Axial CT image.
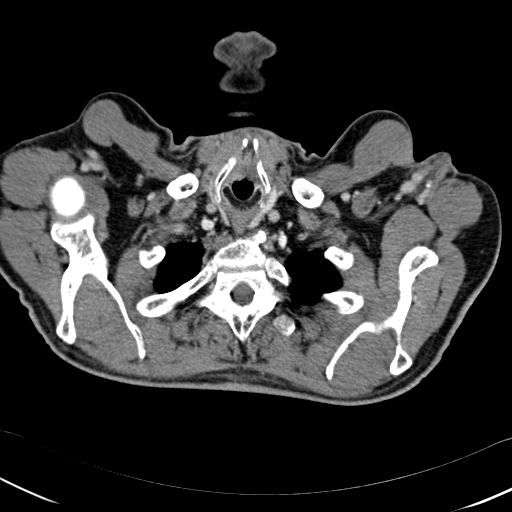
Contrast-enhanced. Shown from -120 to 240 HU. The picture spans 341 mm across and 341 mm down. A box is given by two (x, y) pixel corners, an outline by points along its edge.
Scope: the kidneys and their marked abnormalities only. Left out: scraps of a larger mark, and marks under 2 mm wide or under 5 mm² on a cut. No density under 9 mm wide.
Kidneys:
The slice lies above the level of the kidneys, by roughly 25 cm; no kidney tissue is cut.